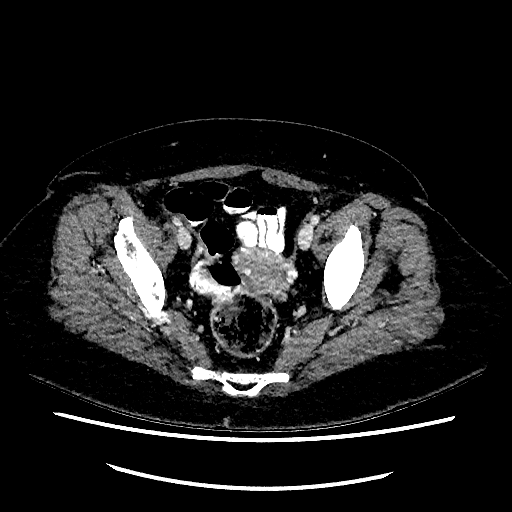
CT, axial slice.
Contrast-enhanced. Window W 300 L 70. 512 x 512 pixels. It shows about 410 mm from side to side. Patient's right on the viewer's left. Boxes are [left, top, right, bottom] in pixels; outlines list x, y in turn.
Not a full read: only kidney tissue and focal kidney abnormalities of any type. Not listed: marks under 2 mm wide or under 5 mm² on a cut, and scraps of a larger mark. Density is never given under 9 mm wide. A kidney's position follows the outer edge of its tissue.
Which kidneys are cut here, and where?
This slice is roughly 9 cm below the level of the kidneys and shows no kidney.
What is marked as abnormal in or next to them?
None.